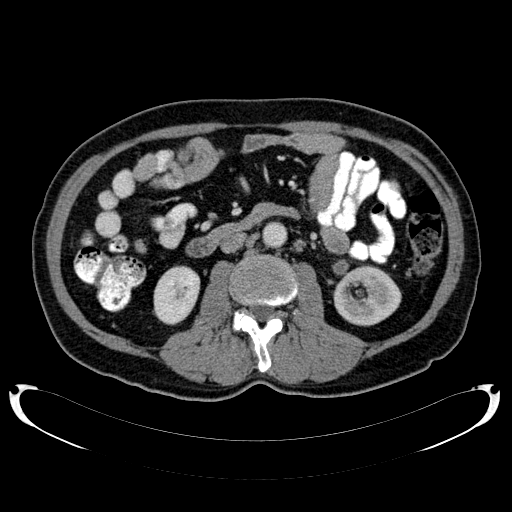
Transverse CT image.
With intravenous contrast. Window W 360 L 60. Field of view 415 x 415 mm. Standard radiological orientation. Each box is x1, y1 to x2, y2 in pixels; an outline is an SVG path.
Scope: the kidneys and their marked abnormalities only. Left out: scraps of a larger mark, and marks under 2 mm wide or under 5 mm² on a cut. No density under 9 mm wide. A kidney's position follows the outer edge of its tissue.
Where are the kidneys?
Right kidney tissue: outline M176 266H185L186 268H189L194 271L199 276L200 287L198 298H196L194 306L192 307L188 315L179 322L169 323L164 322L155 311L154 295L159 280L167 271L175 268Z, at the level of its lower pole. Left kidney tissue: outline M360 266H375L376 268L385 271L394 280V282L401 291V302L396 311L391 316L386 318L384 321L371 324L370 326H361L360 324H355L345 320L338 312L336 306L334 305V290L336 289L339 281L350 271L359 268Z.
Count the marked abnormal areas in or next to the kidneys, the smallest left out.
None.
No focal abnormality is marked in either kidney on this image.